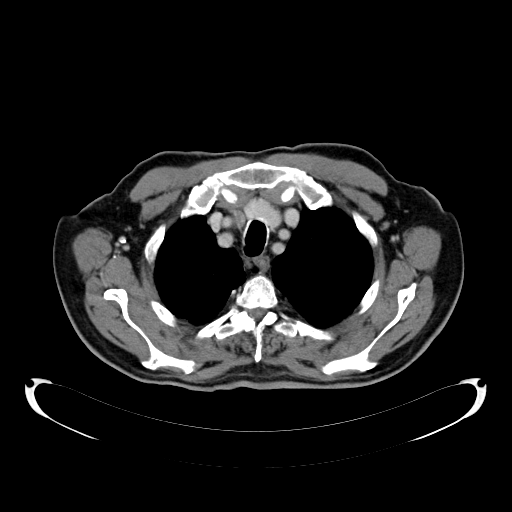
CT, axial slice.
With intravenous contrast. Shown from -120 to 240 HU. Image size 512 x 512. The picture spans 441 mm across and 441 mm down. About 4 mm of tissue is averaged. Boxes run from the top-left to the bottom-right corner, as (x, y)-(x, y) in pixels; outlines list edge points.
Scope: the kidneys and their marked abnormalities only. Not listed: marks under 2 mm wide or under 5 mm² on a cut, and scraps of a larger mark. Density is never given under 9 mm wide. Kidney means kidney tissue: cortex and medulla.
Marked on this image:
This slice is roughly 24 cm above the level of the kidneys and shows no kidney.